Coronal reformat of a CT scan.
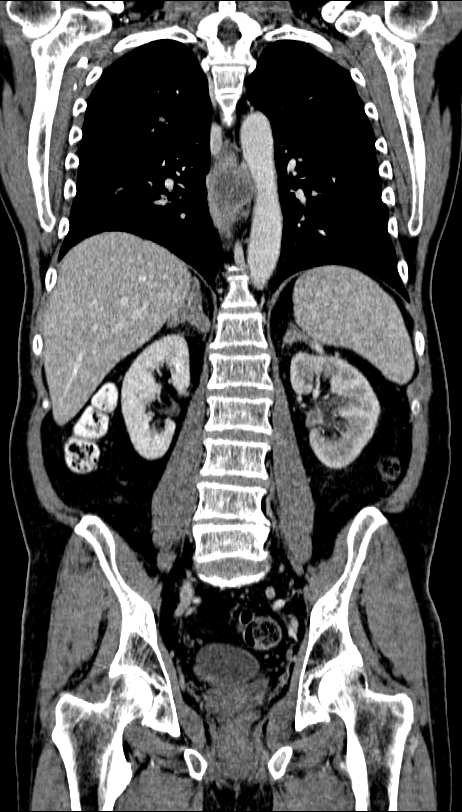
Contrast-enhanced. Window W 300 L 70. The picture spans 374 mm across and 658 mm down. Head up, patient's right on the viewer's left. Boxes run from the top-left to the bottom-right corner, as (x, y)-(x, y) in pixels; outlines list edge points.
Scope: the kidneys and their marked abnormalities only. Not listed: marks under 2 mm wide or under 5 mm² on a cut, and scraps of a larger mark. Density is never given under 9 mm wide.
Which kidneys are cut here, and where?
Right kidney tissue: (120, 333)-(192, 461). Left kidney tissue: outline (297, 353) (310, 353) (318, 357) (321, 357) (323, 355) (327, 357) (338, 357) (344, 361) (347, 361) (368, 380) (379, 402) (380, 415) (374, 435) (372, 436) (368, 444) (365, 446) (363, 451) (360, 453) (360, 455) (349, 466) (345, 468) (328, 468) (324, 466) (312, 450) (310, 444) (310, 430) (313, 427) (321, 427) (328, 437) (332, 437) (335, 439) (337, 438) (343, 432) (345, 428) (345, 421) (339, 415) (338, 411) (340, 401) (338, 396) (342, 395) (340, 394) (334, 394) (329, 381) (323, 377) (318, 378) (315, 383) (309, 387) (308, 395) (300, 397) (297, 396) (291, 385) (290, 373) (292, 358).
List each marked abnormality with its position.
- Lesion in the left renal pelvis, 18 x 13 mm, at (305, 408)-(325, 427); attenuation near 55 HU.
No focal abnormality is marked in the right kidney on this image.